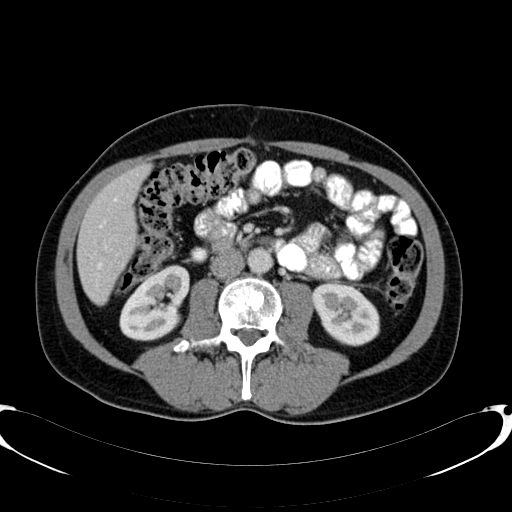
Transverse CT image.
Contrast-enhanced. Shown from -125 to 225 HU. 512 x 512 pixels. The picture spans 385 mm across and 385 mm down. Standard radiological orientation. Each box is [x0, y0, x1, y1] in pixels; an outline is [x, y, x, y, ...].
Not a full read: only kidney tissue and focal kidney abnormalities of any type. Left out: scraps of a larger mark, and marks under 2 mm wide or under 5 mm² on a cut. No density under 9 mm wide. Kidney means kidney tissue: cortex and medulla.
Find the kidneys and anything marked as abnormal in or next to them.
The right renal parenchyma is at [118, 264, 191, 341]. The left renal parenchyma is at [311, 281, 382, 348]; the slice crosses its lower third.
No focal abnormality is recorded in either kidney on this cut.